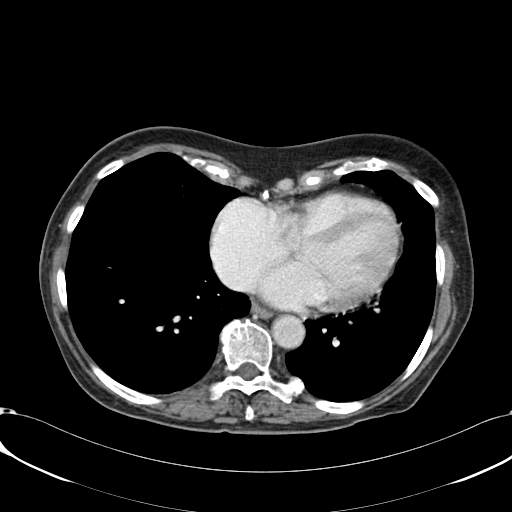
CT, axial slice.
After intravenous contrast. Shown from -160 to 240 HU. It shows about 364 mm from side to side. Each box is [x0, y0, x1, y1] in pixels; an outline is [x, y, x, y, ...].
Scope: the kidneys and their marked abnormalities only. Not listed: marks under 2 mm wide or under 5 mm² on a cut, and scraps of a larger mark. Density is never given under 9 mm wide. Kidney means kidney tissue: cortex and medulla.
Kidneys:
The slice lies above the level of the kidneys, by roughly 10 cm; no kidney tissue is cut.